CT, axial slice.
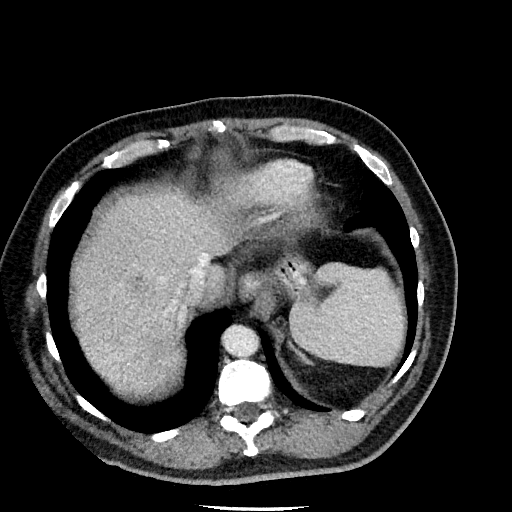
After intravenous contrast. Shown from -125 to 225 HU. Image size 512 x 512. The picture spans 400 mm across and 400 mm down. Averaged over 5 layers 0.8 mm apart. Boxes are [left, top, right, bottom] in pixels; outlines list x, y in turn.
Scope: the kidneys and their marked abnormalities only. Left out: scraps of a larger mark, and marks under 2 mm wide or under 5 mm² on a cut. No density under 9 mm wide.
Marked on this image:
This slice is less than 3 cm above the level of the kidney and shows no kidney.